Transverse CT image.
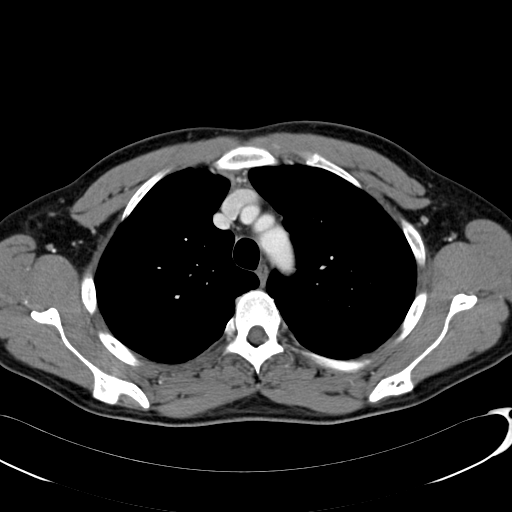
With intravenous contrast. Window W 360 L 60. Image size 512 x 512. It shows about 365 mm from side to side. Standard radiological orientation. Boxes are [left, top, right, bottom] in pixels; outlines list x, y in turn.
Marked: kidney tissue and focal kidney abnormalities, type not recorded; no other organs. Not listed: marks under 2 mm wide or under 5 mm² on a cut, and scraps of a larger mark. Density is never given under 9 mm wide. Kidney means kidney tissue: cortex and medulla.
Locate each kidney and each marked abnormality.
This slice is about 22 cm above the level of the kidneys and shows no kidney.